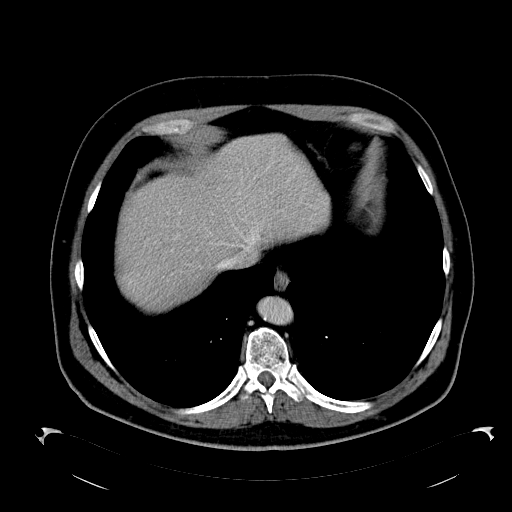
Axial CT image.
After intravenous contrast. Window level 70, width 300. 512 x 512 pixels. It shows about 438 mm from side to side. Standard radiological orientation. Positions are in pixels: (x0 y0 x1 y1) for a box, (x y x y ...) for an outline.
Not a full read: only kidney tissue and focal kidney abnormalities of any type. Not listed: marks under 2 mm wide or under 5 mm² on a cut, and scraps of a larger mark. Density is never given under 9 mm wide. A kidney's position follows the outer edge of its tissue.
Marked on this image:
The slice lies above the level of the kidneys, by roughly 6 cm; no kidney tissue is cut.